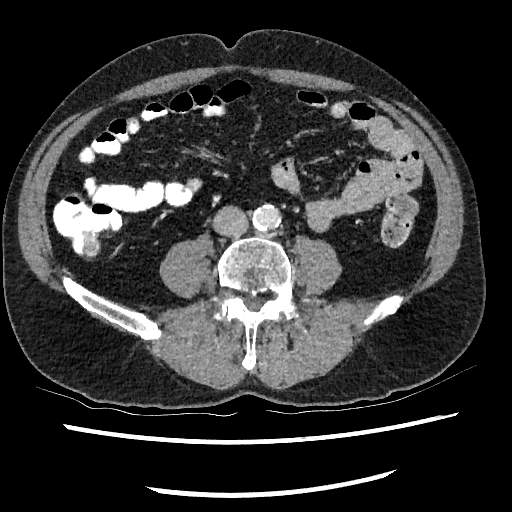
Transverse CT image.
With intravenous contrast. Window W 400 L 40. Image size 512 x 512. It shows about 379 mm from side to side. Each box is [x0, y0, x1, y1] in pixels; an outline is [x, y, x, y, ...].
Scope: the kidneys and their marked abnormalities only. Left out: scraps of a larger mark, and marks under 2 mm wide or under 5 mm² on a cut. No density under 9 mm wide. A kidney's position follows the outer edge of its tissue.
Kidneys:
This slice is about 3 cm below the level of the kidneys and shows no kidney.